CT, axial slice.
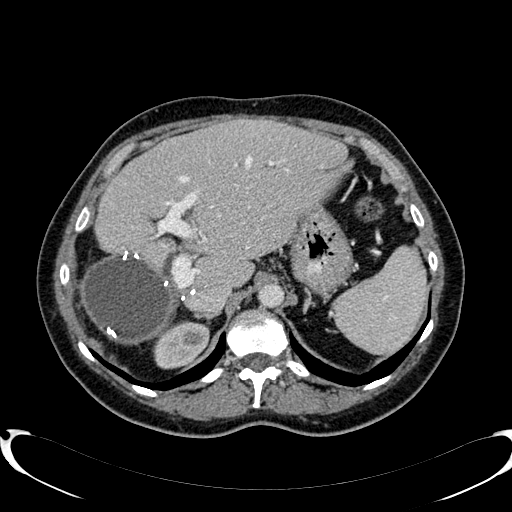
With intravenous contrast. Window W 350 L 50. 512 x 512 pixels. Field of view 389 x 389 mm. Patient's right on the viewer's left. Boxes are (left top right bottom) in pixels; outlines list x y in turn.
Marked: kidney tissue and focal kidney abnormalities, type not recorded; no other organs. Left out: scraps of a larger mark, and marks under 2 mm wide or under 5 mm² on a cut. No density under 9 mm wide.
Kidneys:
Right kidney tissue: (153 322 211 369), at the level of its upper third. The left kidney is not seen on this cut.
The right kidney shows no marked abnormality here.